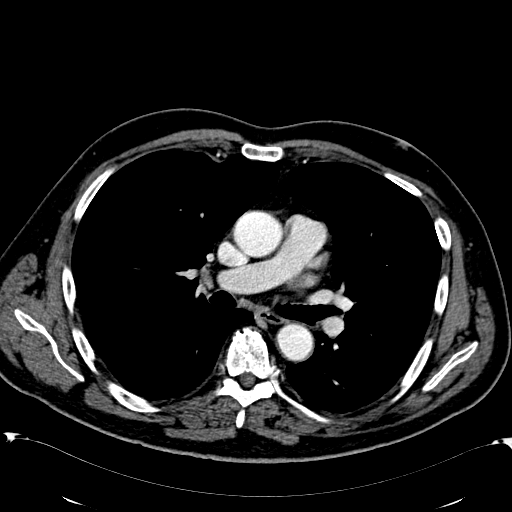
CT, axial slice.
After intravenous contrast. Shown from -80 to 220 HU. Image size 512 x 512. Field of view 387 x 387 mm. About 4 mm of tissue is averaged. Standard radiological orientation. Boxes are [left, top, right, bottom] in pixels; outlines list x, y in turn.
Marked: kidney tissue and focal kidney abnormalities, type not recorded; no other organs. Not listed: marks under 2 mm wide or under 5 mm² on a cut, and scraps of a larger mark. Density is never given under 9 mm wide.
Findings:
The slice lies above the level of the kidneys, by roughly 14 cm; no kidney tissue is cut.